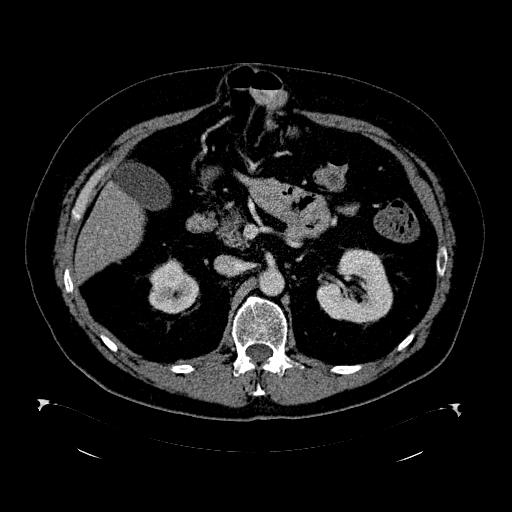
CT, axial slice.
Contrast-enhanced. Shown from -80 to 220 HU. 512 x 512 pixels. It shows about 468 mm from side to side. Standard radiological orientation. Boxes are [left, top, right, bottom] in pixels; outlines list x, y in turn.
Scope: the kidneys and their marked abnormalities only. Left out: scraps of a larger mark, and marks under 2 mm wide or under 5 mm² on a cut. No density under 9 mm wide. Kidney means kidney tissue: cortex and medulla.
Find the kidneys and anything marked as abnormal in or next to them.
Right kidney tissue: [148, 258, 200, 315], cut through its upper pole. Left kidney [315, 248, 395, 325].
No lesion is recorded in either kidney on this cut.